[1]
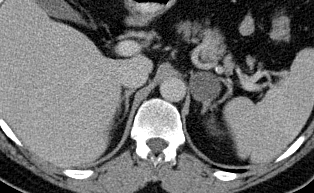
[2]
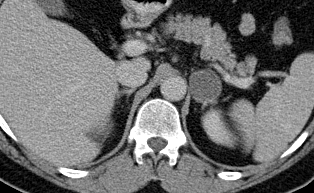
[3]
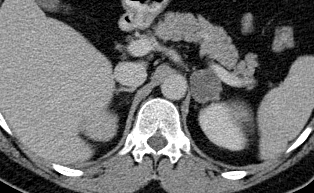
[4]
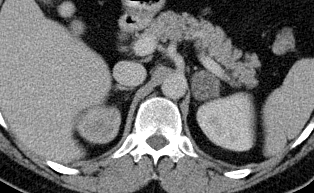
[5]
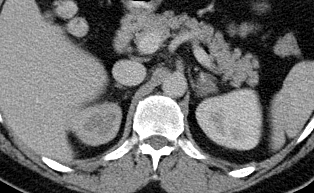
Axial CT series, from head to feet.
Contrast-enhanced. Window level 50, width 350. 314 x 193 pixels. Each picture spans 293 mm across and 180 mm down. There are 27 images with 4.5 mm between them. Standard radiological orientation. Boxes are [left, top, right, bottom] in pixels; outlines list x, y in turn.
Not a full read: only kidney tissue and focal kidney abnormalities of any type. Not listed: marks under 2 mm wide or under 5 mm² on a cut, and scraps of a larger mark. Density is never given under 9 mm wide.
Left kidney: first seen on image 2. The right kidney comes into view on image 2. Images 1 to 5: no lesion recorded.
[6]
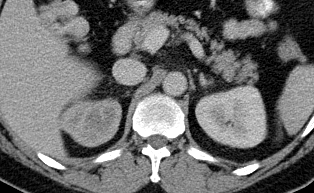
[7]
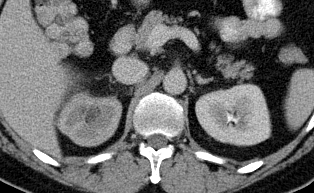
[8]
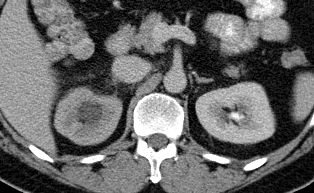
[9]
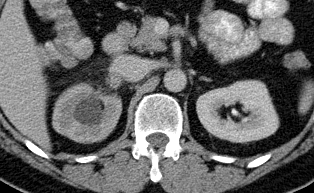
On image 9, right kidney [51, 81, 124, 145] and left kidney [194, 79, 280, 144]. A lesion on the right continues beyond image 9.
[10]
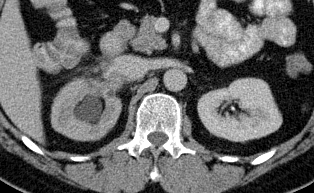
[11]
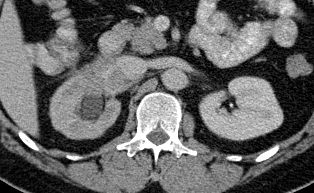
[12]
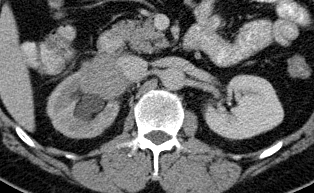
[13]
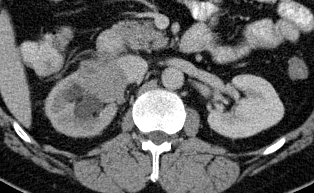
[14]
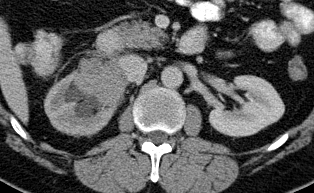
On image 10, right kidney outline [80, 78, 88, 82, 92, 88, 91, 92, 79, 103, 75, 111, 76, 116, 81, 121, 95, 124, 99, 120, 101, 114, 106, 107, 107, 102, 109, 101, 106, 99, 118, 99, 121, 104, 121, 113, 119, 118, 108, 133, 105, 136, 88, 141, 77, 141, 65, 136, 59, 133, 53, 127, 52, 124, 52, 106, 54, 99, 67, 84] and left kidney [197, 77, 283, 143]. A lesion on the right continues beyond image 14.
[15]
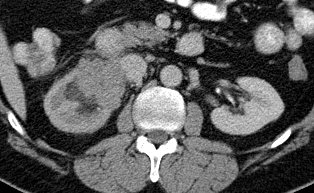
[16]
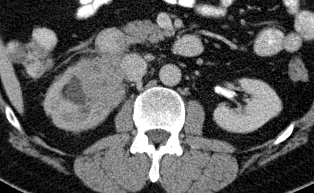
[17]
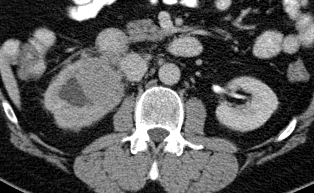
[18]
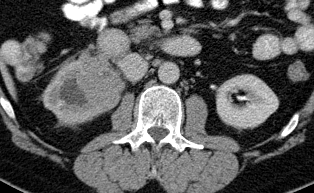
On image 17, left kidney [214, 76, 280, 133]. A lesion on the right continues beyond image 18.
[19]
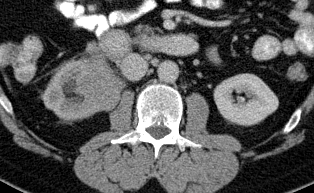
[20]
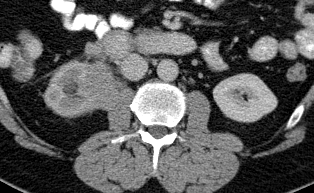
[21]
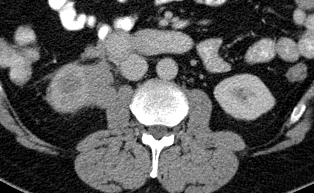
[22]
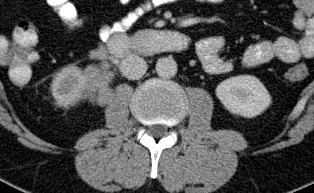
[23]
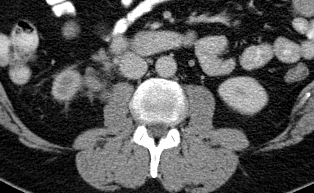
Image 21: left kidney [213, 72, 276, 122]. Lesion of the right kidney, anteromedial part, from the lower third to the middle third, 5.4 x 3.9 cm, seen from image 9 to 23; on image 18 it is at outline [92, 56, 103, 58, 101, 59, 105, 60, 111, 69, 118, 74, 118, 76, 121, 80, 119, 81, 126, 84, 120, 88, 120, 99, 111, 110, 105, 110, 92, 105, 90, 98, 84, 95, 83, 86, 88, 75, 83, 71, 85, 70, 83, 70, 85, 68, 85, 62, 87, 61, 83, 58, 89, 58]; about 65 HU inside, similar to the adjacent parenchyma (65 HU).
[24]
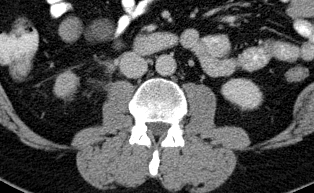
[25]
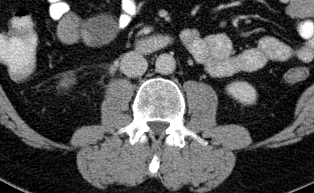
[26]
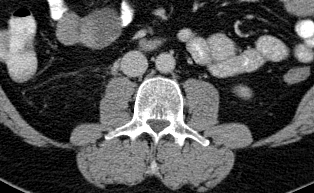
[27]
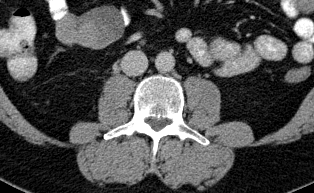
Image 25: right kidney [59, 75, 74, 89] and left kidney [225, 81, 258, 106]. The right kidney ends on image 25. Left kidney: last seen on image 26.
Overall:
Right kidney: about 12.5 cm long, about 170 mL of kidney tissue, one marked lesion seen on these images.
The left kidney measures about 12.5 cm from pole to pole (tissue volume about 220 mL), with no marked lesions.